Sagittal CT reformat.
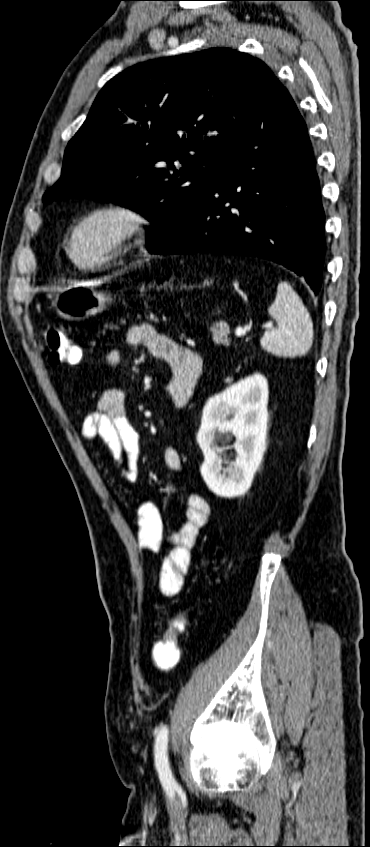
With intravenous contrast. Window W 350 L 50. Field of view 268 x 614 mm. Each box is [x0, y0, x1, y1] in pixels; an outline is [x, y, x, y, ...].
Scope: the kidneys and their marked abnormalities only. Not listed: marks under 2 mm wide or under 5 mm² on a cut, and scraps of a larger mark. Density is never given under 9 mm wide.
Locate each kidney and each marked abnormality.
Left kidney tissue: outline [249, 375, 263, 375, 267, 379, 268, 429, 266, 451, 264, 453, 260, 468, 253, 478, 252, 484, 247, 493, 241, 497, 218, 497, 208, 488, 201, 474, 201, 464, 204, 460, 204, 455, 197, 443, 197, 435, 199, 427, 201, 425, 202, 410, 205, 407, 206, 402, 211, 397, 214, 395, 218, 395, 221, 391, 229, 387, 232, 383, 236, 383].
The left kidney shows no marked lesion here.